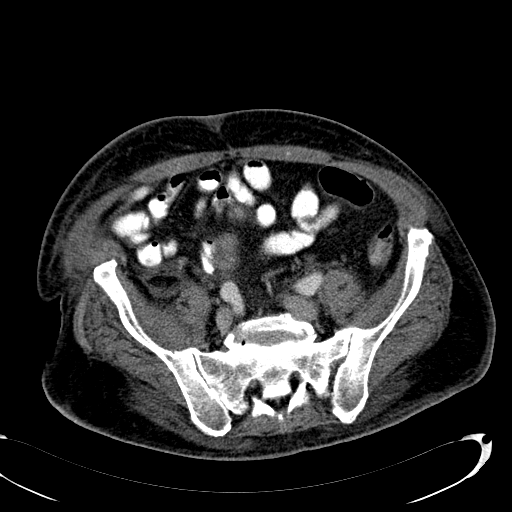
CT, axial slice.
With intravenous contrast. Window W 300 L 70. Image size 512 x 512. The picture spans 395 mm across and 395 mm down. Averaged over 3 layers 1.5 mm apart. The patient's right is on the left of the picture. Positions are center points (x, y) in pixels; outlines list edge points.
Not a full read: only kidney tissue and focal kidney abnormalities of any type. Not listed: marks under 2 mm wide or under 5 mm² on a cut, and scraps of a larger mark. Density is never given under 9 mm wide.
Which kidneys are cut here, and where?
The slice lies below the level of the kidneys, by roughly 3 cm; no kidney tissue is cut.
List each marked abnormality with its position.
None.